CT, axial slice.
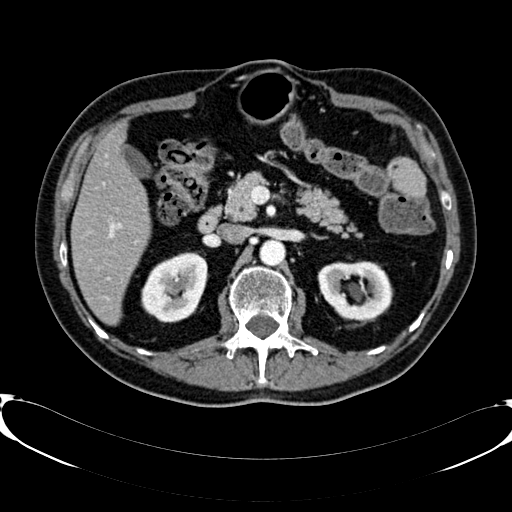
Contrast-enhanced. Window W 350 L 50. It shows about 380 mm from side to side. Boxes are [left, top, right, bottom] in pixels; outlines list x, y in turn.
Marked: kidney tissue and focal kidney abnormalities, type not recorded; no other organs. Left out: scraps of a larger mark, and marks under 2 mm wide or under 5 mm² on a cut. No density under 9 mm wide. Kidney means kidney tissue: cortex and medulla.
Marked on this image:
Right kidney tissue: [141, 251, 210, 324]; the slice crosses its upper pole. The left renal parenchyma is at [316, 259, 394, 323].
No focal abnormality is marked in either kidney on this image.